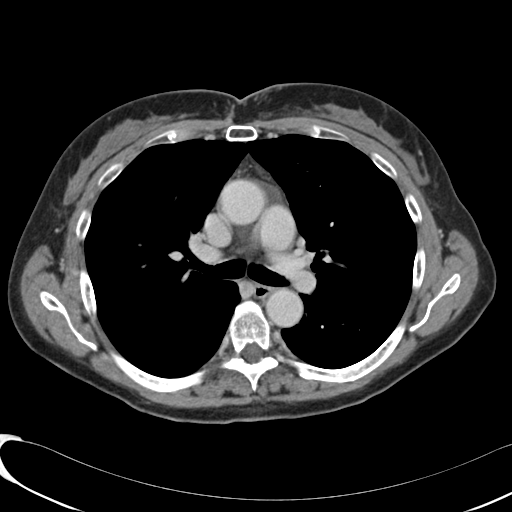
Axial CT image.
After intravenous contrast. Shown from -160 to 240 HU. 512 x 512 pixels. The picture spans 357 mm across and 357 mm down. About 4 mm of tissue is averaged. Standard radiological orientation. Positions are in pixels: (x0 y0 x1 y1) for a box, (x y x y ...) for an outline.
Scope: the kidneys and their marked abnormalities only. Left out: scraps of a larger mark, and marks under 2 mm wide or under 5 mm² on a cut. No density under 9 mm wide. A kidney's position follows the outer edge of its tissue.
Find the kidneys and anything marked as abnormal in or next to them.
This slice is about 16 cm above the level of the kidneys and shows no kidney.